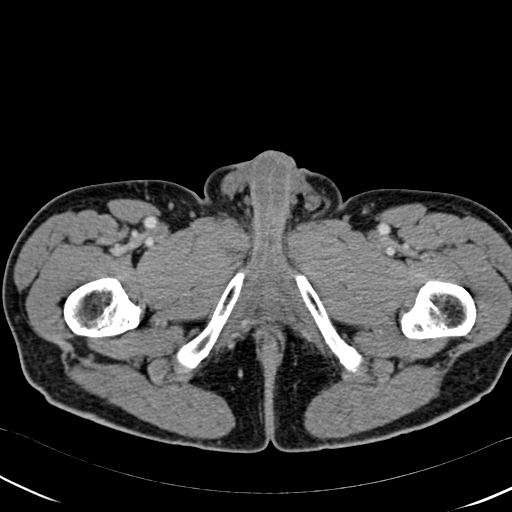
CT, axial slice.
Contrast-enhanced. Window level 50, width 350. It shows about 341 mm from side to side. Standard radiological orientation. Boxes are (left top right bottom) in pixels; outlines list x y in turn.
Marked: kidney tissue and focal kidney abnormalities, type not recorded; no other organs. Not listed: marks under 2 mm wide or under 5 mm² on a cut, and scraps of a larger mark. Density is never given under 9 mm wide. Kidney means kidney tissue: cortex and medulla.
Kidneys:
This slice is about 24 cm below the level of the kidneys and shows no kidney.